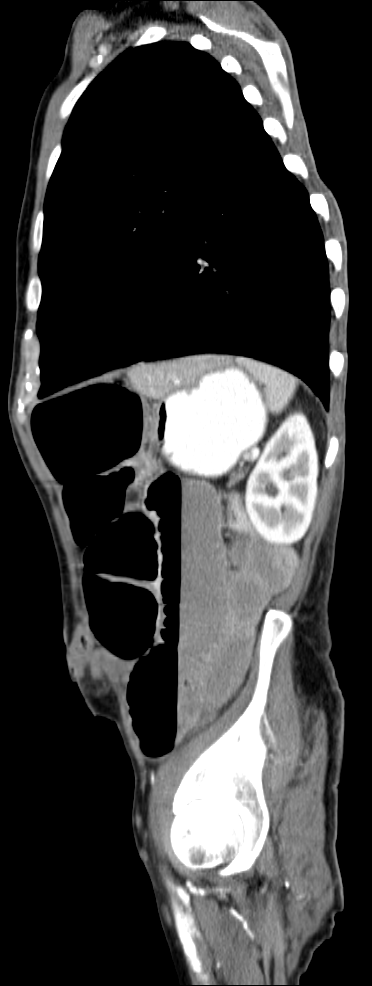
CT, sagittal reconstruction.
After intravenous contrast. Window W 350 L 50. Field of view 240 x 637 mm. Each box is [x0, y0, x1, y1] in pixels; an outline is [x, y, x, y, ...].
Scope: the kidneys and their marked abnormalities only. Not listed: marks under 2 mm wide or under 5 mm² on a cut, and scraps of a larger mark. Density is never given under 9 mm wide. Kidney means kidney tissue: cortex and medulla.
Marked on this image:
Left kidney tissue: [244, 413, 320, 546].
The left kidney shows no marked lesion here.